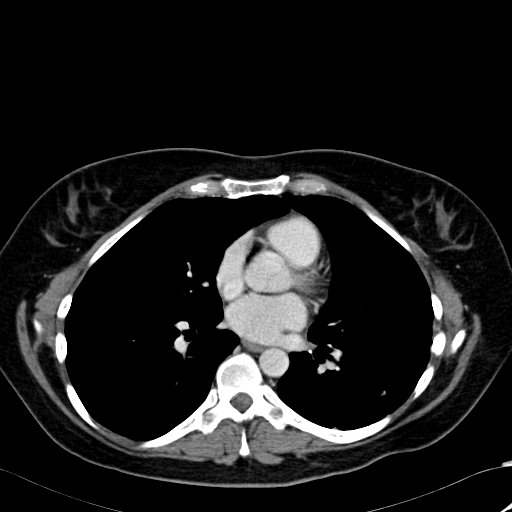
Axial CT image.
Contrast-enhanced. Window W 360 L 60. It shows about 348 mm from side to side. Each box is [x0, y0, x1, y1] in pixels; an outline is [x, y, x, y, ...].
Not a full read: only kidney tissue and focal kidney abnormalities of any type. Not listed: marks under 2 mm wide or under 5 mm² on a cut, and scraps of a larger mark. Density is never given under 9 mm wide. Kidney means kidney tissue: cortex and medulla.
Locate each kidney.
No kidney is on this slice, which lies about 11 cm above the level of the kidneys.
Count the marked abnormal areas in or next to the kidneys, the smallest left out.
None.